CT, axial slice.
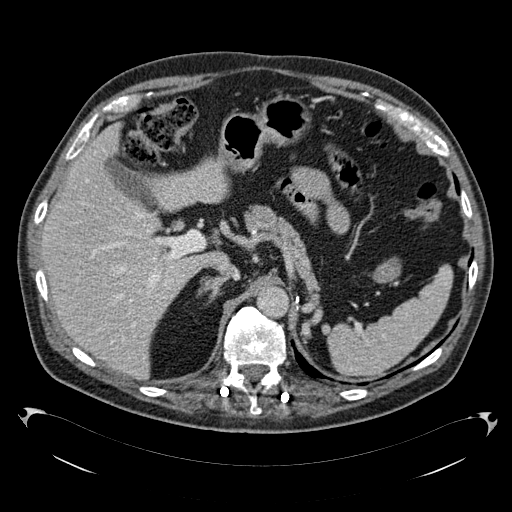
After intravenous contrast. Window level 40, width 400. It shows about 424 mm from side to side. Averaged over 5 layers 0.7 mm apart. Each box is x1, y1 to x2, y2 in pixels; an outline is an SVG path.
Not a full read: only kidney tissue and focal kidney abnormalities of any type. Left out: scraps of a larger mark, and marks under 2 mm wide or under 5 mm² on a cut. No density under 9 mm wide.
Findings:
No kidney is on this slice, which lies less than 3 cm above the level of the kidney.